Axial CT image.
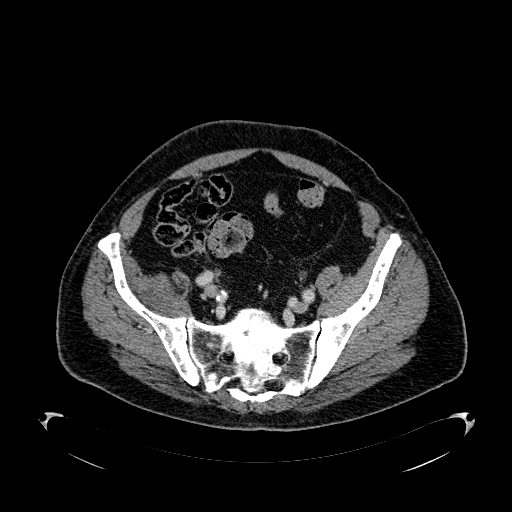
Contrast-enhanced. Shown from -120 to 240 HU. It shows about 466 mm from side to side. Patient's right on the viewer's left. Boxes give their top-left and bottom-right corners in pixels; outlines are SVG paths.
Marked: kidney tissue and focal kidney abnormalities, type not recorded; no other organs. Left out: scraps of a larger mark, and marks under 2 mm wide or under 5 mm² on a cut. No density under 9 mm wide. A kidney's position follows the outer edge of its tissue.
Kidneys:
This slice is roughly 12 cm below the level of the kidneys and shows no kidney.